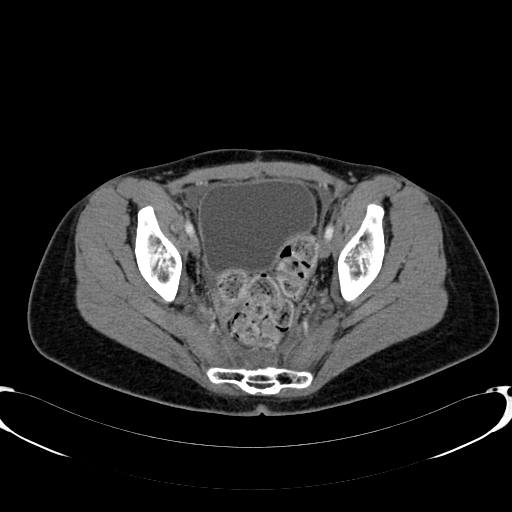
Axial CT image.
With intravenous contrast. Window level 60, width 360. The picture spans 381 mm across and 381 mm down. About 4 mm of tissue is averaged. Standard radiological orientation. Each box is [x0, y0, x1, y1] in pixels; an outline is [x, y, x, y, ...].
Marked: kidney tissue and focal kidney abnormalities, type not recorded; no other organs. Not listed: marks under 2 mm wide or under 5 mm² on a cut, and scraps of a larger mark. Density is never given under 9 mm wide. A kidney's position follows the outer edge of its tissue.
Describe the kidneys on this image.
The slice lies below the level of the kidneys, by about 12 cm; no kidney tissue is cut.